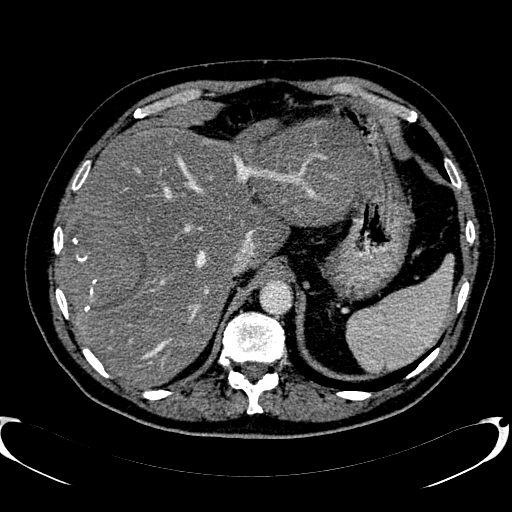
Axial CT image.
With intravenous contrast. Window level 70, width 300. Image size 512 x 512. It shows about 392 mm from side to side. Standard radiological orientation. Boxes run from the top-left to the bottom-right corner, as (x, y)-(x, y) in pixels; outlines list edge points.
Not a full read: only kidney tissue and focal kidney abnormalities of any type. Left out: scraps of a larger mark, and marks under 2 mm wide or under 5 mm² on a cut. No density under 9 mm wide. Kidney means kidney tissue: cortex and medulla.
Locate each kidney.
No kidney is on this slice, which lies less than 3 cm above the level of the kidneys.
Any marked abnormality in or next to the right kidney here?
No.
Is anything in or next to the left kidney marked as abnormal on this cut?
No.